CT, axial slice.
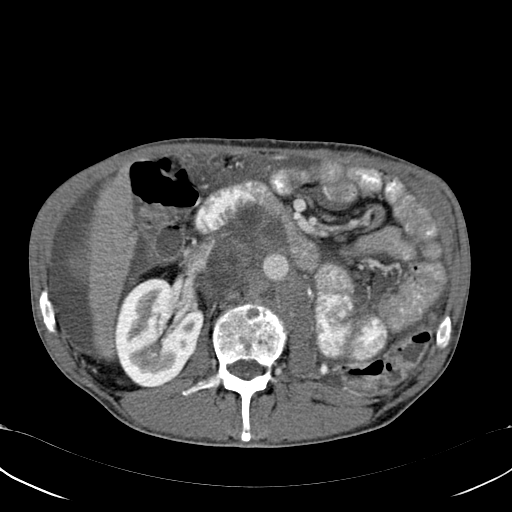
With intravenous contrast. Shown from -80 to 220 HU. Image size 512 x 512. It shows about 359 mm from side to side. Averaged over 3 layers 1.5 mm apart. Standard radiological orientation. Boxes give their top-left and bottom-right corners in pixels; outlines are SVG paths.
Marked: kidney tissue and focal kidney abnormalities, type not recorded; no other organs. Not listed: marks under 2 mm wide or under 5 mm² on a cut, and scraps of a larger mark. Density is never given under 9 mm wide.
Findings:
Right kidney tissue: x1=114 y1=277 x2=205 y2=389; the slice crosses its interpolar region. There is no left kidney.
The right kidney shows no marked focal lesion here.